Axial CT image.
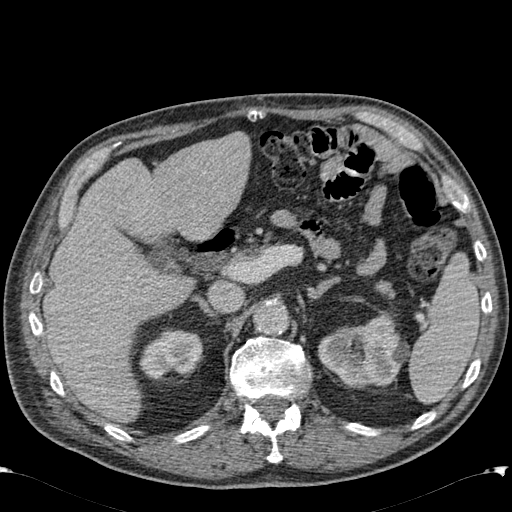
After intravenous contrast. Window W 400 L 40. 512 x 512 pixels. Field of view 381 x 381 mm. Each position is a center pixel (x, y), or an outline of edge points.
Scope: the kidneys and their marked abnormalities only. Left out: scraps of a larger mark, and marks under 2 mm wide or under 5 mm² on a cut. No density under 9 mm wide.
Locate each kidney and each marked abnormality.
Right kidney tissue: outline (167, 330) (185, 331) (197, 336) (202, 344) (202, 356) (195, 367) (187, 374) (181, 374) (175, 371) (170, 371) (167, 372) (160, 380) (149, 380) (140, 368) (141, 355) (149, 341) (154, 341) (160, 338) (161, 335); the slice crosses its upper pole. Left kidney tissue: outline (383, 317) (391, 318) (396, 324) (397, 336) (400, 343) (394, 350) (392, 357) (395, 362) (402, 364) (399, 367) (398, 372) (392, 382) (386, 386) (378, 386) (375, 384) (348, 386) (334, 372) (322, 364) (319, 358) (319, 346) (321, 342) (325, 338) (336, 332) (350, 329) (347, 328) (360, 328) (376, 318); the slice crosses its upper pole.
[{"finding": "abnormality", "kidney": "left", "site": "lateral part", "size": "16 mm", "density": "average density 15 HU, near water density", "location": "center (400, 352)"}]
The right kidney shows no marked abnormality here.